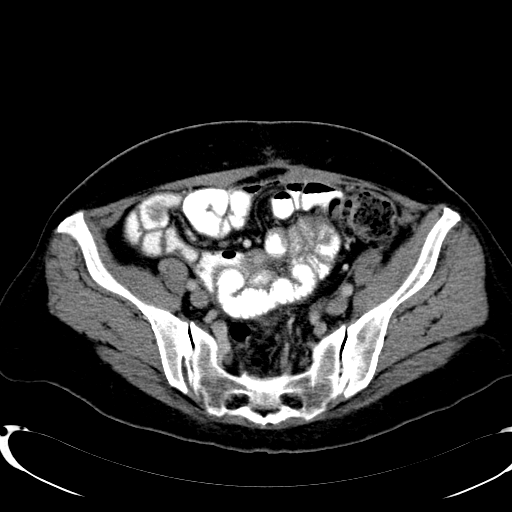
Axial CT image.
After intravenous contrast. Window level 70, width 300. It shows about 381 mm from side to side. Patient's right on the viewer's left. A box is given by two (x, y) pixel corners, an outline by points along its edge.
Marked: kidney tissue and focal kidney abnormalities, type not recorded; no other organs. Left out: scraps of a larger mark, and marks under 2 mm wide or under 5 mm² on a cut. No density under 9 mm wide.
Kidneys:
The slice lies below the level of the kidneys, by about 8 cm; no kidney tissue is cut.